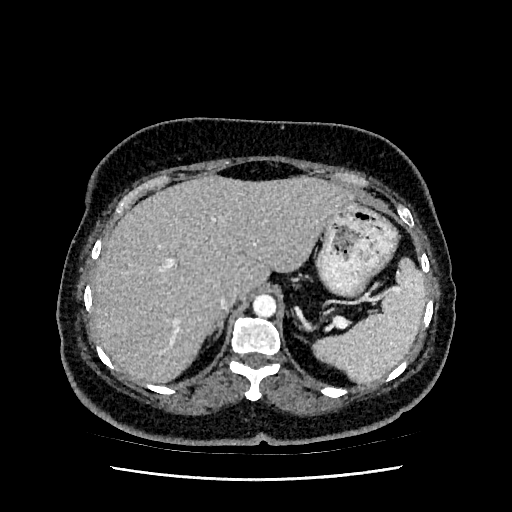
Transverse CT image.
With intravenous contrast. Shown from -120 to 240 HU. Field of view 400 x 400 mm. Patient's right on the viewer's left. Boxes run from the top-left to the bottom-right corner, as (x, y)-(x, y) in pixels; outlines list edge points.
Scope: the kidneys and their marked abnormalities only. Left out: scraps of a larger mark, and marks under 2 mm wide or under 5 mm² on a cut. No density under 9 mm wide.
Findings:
This slice is less than 3 cm above the level of the kidneys and shows no kidney.